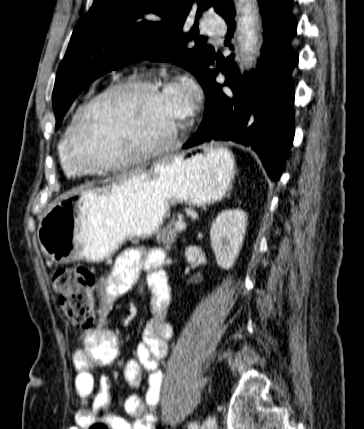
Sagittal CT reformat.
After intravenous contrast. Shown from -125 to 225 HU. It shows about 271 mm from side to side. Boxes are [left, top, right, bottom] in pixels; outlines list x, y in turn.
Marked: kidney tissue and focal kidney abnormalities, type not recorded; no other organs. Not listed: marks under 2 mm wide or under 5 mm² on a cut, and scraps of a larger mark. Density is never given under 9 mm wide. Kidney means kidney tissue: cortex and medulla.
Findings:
Left kidney tissue: [209, 208, 248, 270].
No abnormality is recorded in the left kidney on this cut.